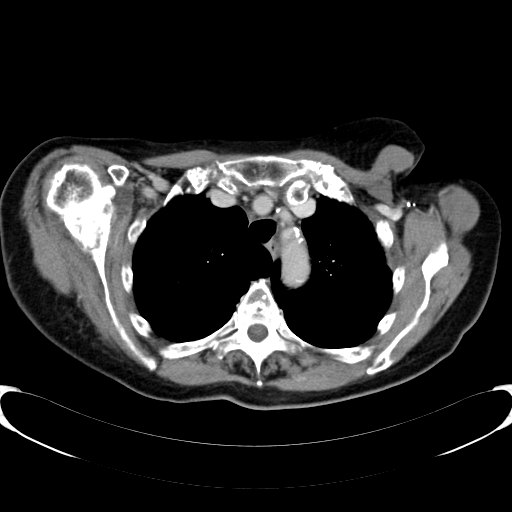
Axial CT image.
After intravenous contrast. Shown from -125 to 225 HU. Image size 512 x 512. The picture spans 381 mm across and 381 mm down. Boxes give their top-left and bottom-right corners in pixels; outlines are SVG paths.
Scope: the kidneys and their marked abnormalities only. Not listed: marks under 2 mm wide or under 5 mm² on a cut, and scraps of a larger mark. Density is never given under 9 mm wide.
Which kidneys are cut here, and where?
This slice is roughly 16 cm above the level of the kidneys and shows no kidney.
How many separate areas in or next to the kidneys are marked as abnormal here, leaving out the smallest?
None.